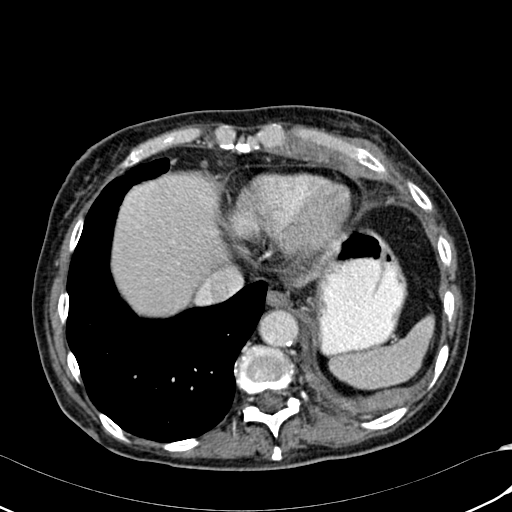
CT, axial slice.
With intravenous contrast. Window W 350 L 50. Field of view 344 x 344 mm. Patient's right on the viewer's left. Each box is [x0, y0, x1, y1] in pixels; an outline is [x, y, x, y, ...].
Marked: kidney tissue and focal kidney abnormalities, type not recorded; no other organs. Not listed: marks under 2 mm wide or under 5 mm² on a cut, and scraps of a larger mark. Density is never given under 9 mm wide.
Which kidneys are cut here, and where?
The slice lies above the level of the kidneys, by roughly 5 cm; no kidney tissue is cut.
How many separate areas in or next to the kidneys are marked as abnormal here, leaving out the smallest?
None.